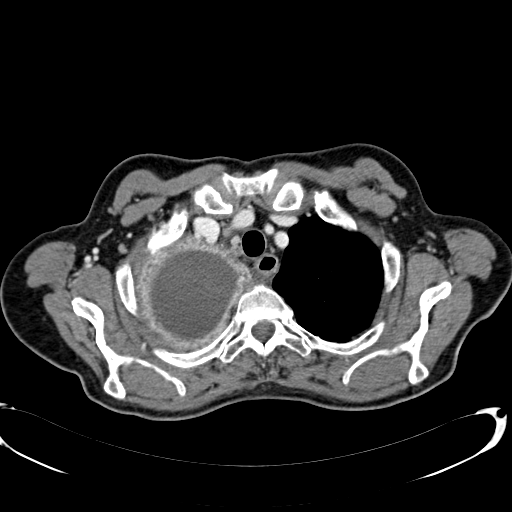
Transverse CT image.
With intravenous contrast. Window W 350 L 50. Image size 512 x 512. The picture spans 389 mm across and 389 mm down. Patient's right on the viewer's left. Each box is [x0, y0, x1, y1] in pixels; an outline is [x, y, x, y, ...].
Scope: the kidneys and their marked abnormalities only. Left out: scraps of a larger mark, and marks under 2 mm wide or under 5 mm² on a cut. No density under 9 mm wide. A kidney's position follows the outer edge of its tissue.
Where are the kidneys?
No kidney is on this slice, which lies roughly 24 cm above the level of the kidney.
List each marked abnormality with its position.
None.